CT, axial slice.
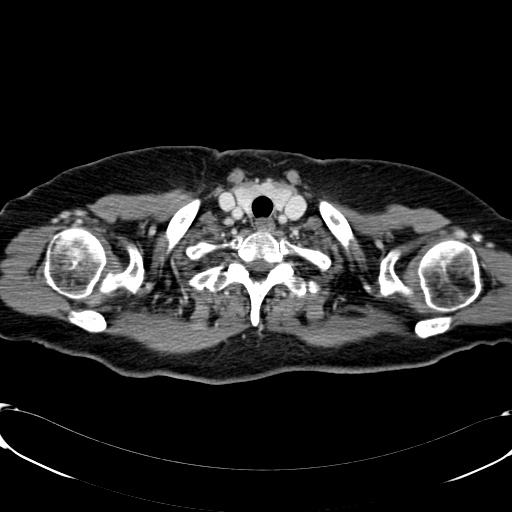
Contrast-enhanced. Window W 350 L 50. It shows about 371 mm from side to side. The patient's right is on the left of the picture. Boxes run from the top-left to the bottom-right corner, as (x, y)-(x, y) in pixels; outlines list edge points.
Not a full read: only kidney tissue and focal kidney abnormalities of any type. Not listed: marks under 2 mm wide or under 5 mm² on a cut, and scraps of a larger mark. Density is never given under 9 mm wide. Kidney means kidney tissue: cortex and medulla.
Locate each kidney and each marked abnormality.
This slice is roughly 24 cm above the level of the kidneys and shows no kidney.